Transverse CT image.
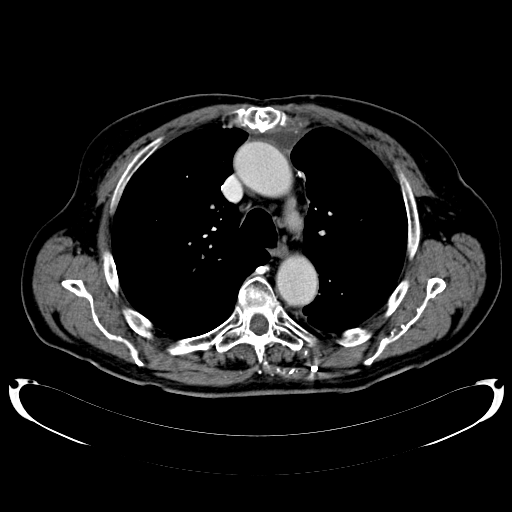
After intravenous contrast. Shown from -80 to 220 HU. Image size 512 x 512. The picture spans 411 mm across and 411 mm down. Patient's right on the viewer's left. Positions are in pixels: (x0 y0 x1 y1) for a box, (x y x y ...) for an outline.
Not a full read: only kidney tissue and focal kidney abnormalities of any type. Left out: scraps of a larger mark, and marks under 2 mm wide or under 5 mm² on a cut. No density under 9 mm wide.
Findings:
This slice is about 19 cm above the level of the kidneys and shows no kidney.